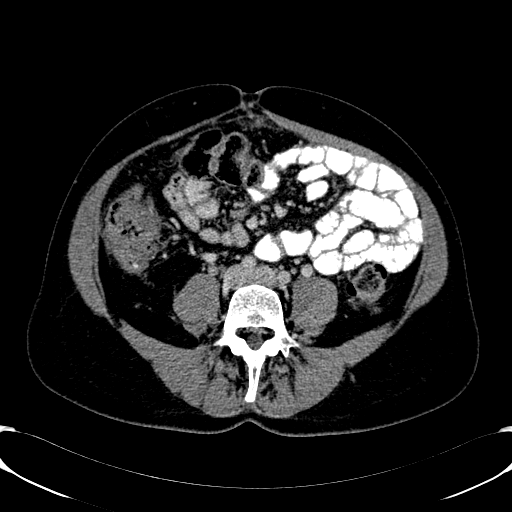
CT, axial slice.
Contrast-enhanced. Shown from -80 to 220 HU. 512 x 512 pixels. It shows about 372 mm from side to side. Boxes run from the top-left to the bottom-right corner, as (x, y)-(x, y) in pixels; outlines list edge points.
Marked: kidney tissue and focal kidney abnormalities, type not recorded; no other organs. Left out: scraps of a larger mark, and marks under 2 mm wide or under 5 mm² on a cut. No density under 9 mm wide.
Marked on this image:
The slice lies below the level of the kidneys, by less than 3 cm; no kidney tissue is cut.